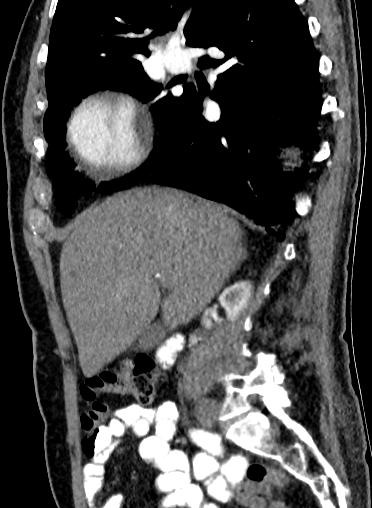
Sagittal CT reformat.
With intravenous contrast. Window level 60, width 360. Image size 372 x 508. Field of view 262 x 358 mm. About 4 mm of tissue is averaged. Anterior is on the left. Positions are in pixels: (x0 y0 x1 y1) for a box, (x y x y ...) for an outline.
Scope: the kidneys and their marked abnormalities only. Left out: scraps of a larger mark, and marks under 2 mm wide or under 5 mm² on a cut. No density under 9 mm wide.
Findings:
The right renal parenchyma is at (217 280 255 318).
No abnormality is recorded in the right kidney on this cut.